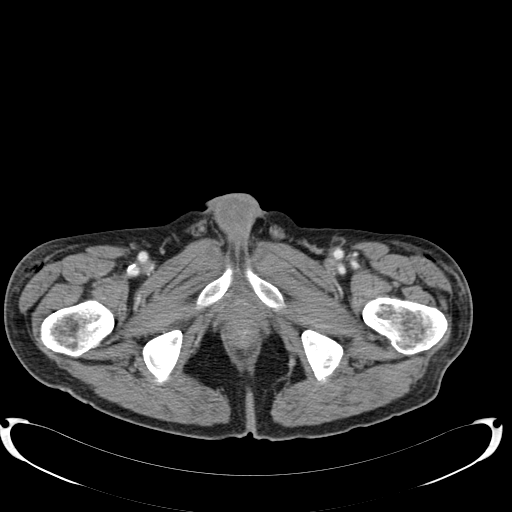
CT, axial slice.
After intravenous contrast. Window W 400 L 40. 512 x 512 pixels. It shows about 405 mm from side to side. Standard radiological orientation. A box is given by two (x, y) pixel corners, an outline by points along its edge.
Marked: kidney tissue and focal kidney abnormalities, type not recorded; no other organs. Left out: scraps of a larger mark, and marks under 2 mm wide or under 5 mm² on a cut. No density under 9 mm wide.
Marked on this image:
This slice is roughly 20 cm below the level of the kidney and shows no kidney.